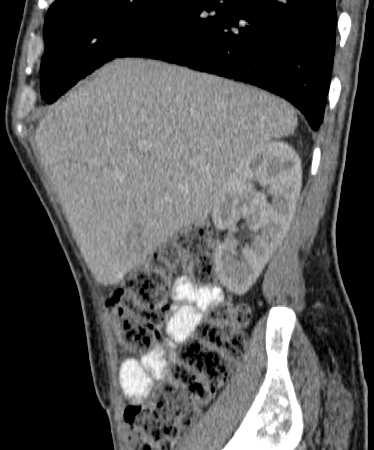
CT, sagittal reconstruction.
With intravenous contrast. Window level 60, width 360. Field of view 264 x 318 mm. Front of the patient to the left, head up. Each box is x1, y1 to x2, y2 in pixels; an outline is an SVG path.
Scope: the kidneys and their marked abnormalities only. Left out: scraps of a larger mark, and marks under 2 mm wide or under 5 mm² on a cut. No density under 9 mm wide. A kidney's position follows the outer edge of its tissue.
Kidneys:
Right kidney tissue: outline M274 140L283 144H289L294 149L301 160V193L290 227L275 255L263 270L257 282L250 288L247 293L245 295H234L220 282L217 276L215 263L216 248L224 238L234 237L238 238L235 245L236 248L234 251L239 252L247 246H249L255 238L253 234L245 224V220L241 217L239 218L240 220L233 223L226 229H217L212 221L214 198L219 194L222 185L233 175L251 149L261 144H267Z.
No abnormality is recorded in the right kidney on this cut.